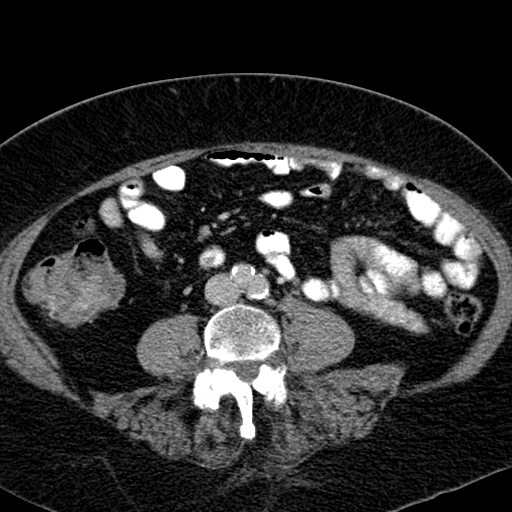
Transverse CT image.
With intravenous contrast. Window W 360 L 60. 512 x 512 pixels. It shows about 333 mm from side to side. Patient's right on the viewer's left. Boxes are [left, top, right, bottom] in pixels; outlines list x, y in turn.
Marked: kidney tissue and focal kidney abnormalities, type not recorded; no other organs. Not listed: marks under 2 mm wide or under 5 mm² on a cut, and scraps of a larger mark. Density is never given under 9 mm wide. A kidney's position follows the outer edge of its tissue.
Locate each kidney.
The slice lies below the level of the kidneys, by less than 3 cm; no kidney tissue is cut.
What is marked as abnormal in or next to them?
None.